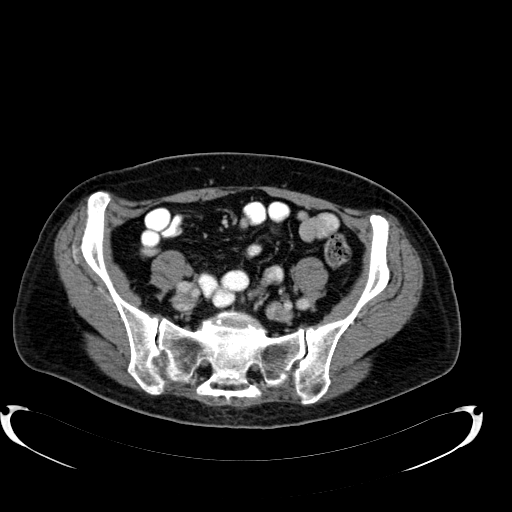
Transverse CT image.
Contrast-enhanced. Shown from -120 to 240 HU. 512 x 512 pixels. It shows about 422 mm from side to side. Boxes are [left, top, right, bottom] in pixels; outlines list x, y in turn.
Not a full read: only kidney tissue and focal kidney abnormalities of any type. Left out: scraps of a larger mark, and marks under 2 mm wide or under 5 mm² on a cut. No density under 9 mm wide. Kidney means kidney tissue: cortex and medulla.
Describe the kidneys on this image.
The slice lies below the level of the kidneys, by about 9 cm; no kidney tissue is cut.